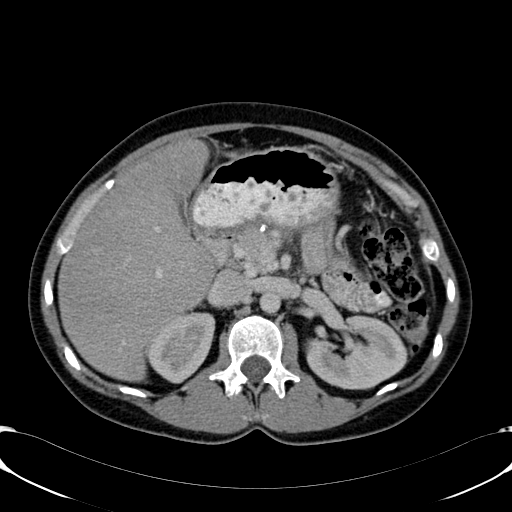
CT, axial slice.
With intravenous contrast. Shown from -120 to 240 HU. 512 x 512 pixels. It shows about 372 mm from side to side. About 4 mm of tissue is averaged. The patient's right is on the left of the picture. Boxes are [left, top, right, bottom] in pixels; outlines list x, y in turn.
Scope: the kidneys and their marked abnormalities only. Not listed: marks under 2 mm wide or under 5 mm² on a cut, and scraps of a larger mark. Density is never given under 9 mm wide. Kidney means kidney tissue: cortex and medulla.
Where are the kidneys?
The right renal parenchyma is at [145, 311, 217, 385], cut through its upper pole. Left kidney tissue: [304, 313, 408, 391], cut through its interpolar region.
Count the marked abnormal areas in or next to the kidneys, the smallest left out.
None.
No focal abnormality is marked in either kidney on this image.